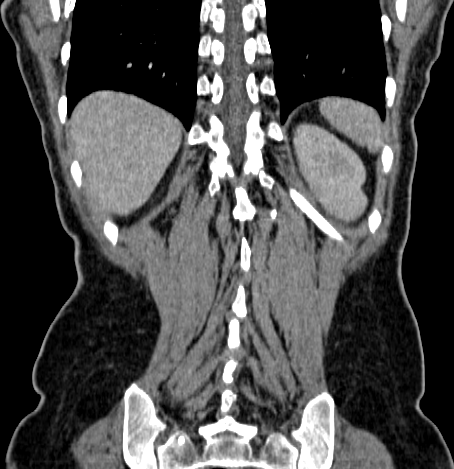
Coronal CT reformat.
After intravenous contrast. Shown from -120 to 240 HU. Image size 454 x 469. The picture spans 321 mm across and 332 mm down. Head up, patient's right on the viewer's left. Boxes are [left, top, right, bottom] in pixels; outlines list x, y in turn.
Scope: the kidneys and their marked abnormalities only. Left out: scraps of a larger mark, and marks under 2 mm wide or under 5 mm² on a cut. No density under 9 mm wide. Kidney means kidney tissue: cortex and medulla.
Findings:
The right kidney is not seen on this cut. Left kidney [291, 121, 368, 221].
No focal abnormality is recorded in the left kidney on this cut.